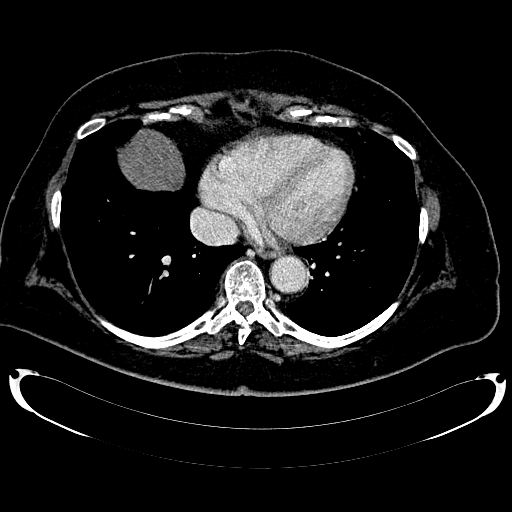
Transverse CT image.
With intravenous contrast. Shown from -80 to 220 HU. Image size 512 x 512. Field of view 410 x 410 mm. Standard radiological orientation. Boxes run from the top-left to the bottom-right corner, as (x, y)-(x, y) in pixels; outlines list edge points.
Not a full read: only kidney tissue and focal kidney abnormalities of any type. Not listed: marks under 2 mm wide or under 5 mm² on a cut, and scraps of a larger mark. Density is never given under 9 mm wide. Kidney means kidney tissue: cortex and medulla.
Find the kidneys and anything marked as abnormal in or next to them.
The slice lies above the level of the kidney, by roughly 12 cm; no kidney tissue is cut.